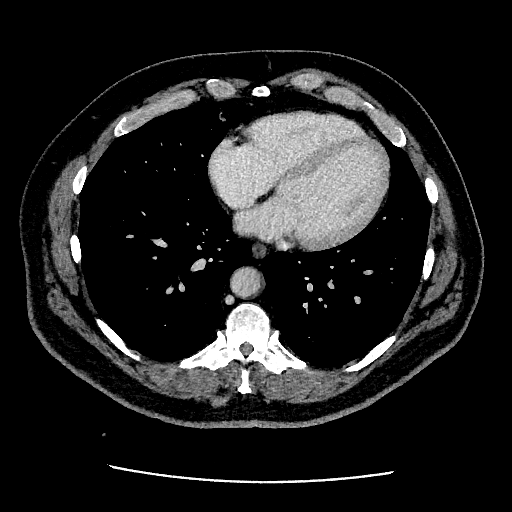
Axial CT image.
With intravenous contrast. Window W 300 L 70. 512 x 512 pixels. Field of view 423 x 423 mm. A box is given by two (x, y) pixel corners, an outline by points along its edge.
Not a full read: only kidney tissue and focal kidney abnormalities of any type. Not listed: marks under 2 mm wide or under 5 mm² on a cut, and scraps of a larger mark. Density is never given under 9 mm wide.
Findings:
This slice is about 9 cm above the level of the kidneys and shows no kidney.